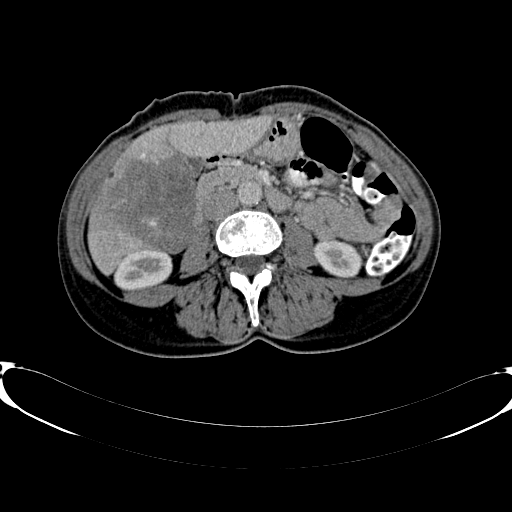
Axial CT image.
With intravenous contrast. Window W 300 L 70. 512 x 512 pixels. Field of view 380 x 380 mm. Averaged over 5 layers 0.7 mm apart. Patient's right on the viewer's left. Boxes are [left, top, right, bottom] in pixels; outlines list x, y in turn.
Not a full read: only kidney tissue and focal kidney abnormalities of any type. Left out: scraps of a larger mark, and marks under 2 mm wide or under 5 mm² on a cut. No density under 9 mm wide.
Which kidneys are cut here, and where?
Right kidney [113, 249, 174, 292], at the level of its lower pole. Left kidney [313, 238, 366, 280], at the level of its lower pole.
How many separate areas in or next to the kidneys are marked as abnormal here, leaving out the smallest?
None.
No abnormality is recorded in either kidney on this cut.